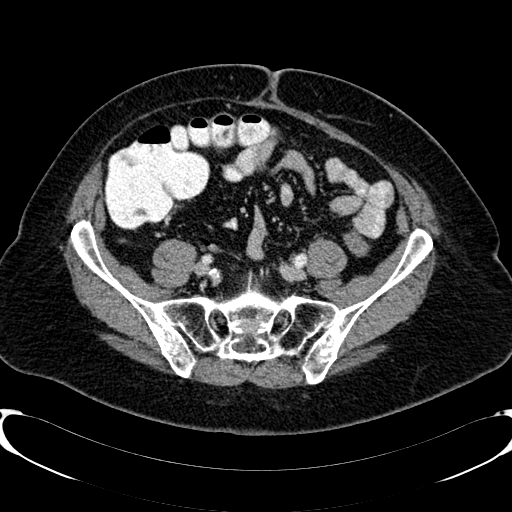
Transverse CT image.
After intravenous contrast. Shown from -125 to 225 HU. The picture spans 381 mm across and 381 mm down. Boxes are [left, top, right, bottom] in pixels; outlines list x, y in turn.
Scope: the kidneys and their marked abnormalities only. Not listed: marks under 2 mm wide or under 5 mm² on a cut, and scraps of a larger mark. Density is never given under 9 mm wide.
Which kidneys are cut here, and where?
This slice is about 6 cm below the level of the kidneys and shows no kidney.
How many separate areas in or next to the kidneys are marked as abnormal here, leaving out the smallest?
None.